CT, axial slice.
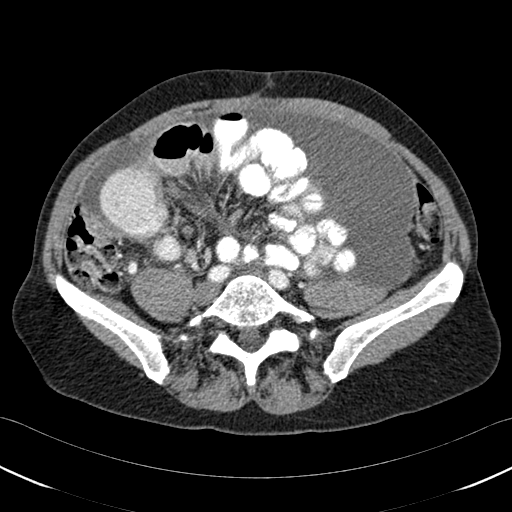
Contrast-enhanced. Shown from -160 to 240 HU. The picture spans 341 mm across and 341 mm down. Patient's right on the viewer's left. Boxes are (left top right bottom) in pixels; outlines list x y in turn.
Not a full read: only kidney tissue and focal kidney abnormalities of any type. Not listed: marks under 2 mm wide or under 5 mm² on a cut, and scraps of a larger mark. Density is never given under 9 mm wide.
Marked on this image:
This slice is about 6 cm below the level of the kidneys and shows no kidney.